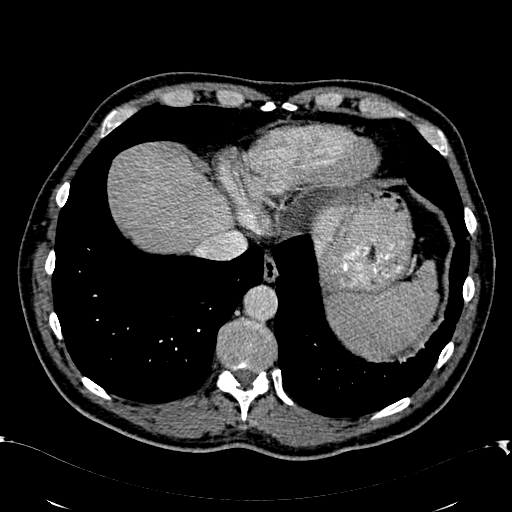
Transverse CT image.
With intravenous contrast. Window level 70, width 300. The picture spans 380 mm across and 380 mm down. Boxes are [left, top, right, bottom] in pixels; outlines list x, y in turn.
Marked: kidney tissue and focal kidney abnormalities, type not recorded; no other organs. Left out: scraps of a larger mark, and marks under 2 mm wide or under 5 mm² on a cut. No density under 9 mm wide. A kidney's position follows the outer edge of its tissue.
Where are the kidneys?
The slice lies above the level of the kidneys, by roughly 3 cm; no kidney tissue is cut.
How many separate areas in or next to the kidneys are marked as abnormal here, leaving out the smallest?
None.